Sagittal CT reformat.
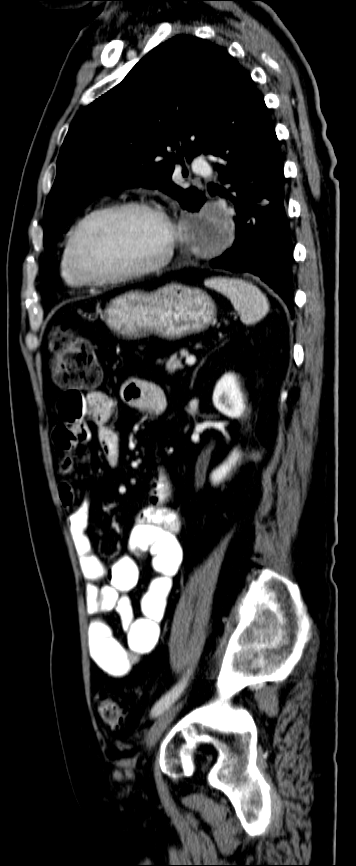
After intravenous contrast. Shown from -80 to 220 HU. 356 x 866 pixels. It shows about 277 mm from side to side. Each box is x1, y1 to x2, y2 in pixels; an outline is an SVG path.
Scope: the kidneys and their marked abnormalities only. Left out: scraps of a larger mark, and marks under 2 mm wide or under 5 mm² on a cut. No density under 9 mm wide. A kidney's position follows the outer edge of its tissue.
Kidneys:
Left kidney tissue: in two parts, outline M235 449L241 452V457L234 466L231 474L224 479L220 484H214L211 480V473Z and outline M230 371H233L241 377L243 396L246 402L245 413L243 417L240 419L223 415L216 409L213 404V392L217 382L221 376Z.
Left renal abnormality, at x1=241 y1=449 x2=264 y2=465; seen only at its margin on this cut.